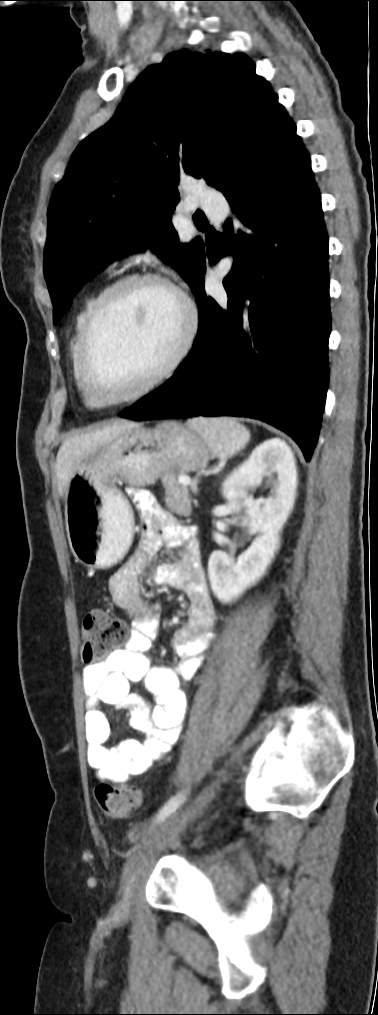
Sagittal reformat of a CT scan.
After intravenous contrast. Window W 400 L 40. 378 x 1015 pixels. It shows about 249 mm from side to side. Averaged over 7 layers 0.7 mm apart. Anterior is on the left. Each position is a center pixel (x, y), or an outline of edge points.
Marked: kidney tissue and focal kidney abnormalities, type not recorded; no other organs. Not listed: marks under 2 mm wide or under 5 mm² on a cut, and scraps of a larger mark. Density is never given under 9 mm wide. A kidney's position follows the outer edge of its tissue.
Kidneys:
Left kidney tissue: outline (270, 438) (279, 438) (287, 443) (296, 459) (298, 484) (295, 502) (287, 522) (281, 531) (278, 549) (264, 575) (257, 582) (251, 585) (242, 595) (235, 598) (232, 601) (224, 602) (219, 600) (214, 595) (211, 587) (208, 570) (208, 564) (211, 555) (216, 551) (225, 551) (232, 554) (235, 559) (237, 559) (250, 547) (258, 536) (256, 534) (247, 533) (245, 529) (245, 522) (242, 517) (242, 511) (246, 509) (239, 504) (234, 504) (227, 501) (224, 497) (224, 482) (236, 468) (239, 467) (249, 458) (253, 451) (260, 444).
The left kidney shows no marked lesion here.